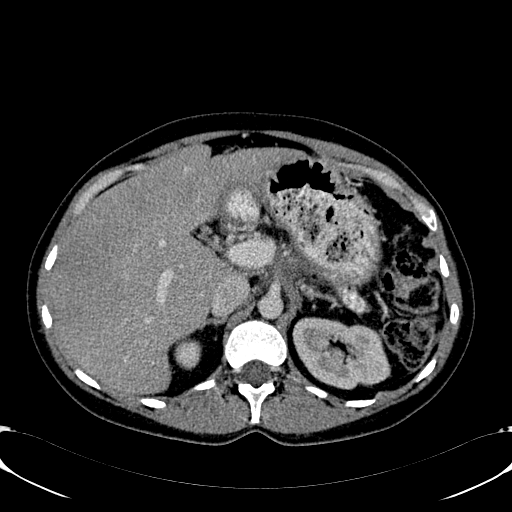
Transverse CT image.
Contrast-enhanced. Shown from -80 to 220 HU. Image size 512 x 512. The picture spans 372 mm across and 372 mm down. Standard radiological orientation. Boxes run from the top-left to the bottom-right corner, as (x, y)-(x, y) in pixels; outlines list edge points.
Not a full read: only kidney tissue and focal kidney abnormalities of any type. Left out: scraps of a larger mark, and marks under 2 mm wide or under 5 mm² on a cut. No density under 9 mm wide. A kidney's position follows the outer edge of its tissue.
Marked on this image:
Right kidney tissue: (171, 336)-(203, 372), at the level of its upper pole. The left renal parenchyma is at (290, 316)-(392, 391).
No focal lesion is recorded in either kidney on this cut.